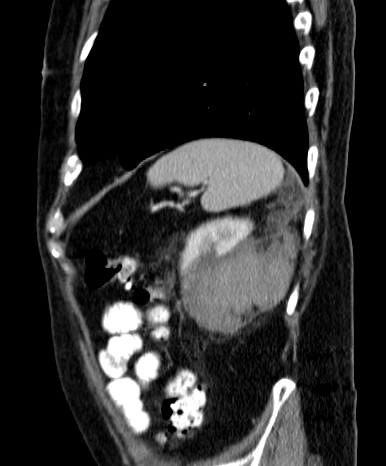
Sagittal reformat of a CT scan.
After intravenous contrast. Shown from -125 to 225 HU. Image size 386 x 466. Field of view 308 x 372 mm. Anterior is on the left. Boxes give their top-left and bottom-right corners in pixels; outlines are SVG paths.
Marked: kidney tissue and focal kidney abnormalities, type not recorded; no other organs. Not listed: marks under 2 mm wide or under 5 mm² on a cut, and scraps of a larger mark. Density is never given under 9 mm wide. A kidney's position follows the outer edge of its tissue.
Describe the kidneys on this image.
Left kidney tissue: outline M226 217L248 220L254 238L244 239L238 242L229 252H226L224 254L218 253V248L216 246H210L205 250H201L196 262L193 263L190 267H188L184 272H181L180 261L189 236L197 228L210 220Z.
- 126 x 76 mm focal lesion of the left kidney, outline M278 199H286L288 201H299L301 205L299 210L293 215L289 224L297 230L296 235L298 237L299 246L296 249L298 250L297 259L296 261H293L291 263L293 266V277L287 292L279 302L271 306L265 312L258 311V307L253 303L251 307V309L253 311L247 313L251 317H246L244 319L243 325L238 328L237 332L221 333L218 331L207 330L205 326L193 317L188 309L180 302L182 299V281L185 269L196 261L200 250H203L209 246H217L219 253H224L228 252L230 248H232L235 245V243L242 239L262 238L265 233L273 231L275 228L273 225L270 223V214L275 210H282L287 208L279 206L277 204Z; mean about 45 HU, lower than the kidney tissue beside it (about 125 HU).